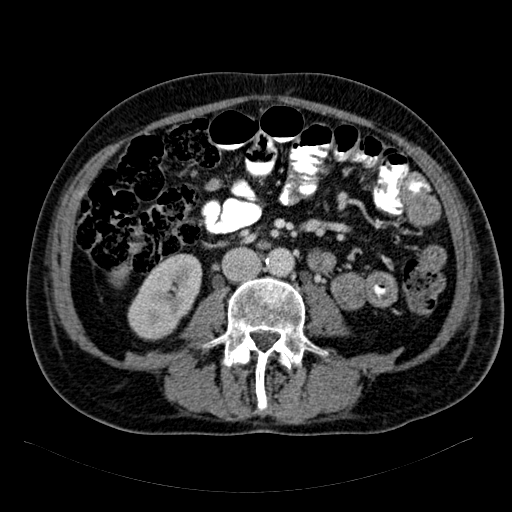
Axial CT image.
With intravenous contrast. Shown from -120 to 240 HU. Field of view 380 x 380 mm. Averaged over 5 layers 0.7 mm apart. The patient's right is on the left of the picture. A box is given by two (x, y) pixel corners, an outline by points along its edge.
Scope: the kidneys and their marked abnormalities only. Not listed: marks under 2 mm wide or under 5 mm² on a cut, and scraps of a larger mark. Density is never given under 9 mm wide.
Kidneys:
Right kidney (127, 253)-(203, 341); the slice crosses its lower pole. The left kidney is not seen on this cut.
No focal abnormality is marked in the right kidney on this image.